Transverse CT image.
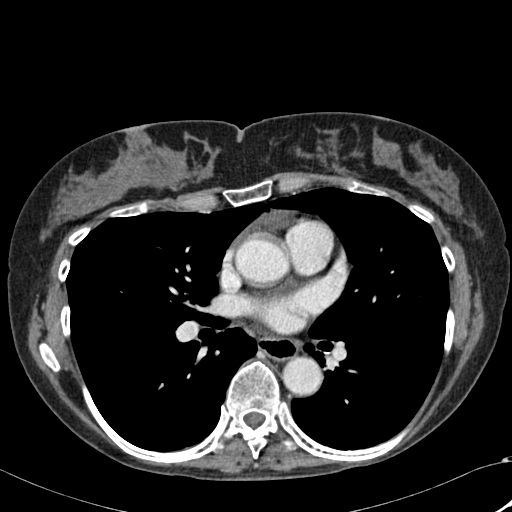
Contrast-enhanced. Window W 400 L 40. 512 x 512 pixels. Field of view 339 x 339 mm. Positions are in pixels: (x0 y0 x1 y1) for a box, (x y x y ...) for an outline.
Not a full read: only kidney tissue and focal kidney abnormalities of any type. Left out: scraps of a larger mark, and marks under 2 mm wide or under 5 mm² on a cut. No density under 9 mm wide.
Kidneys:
The slice lies above the level of the kidney, by roughly 12 cm; no kidney tissue is cut.